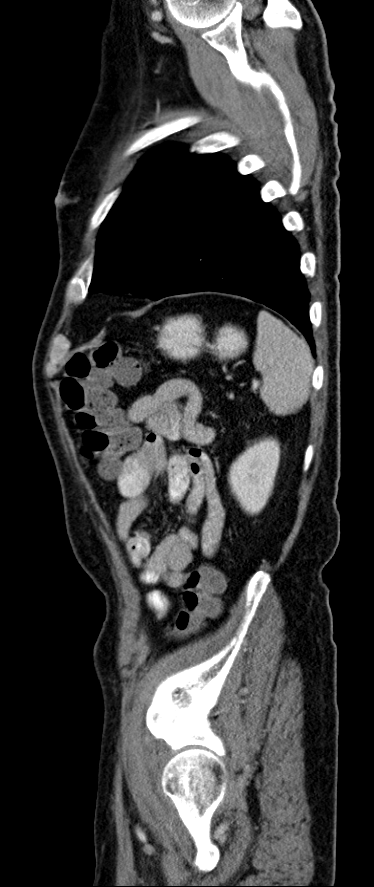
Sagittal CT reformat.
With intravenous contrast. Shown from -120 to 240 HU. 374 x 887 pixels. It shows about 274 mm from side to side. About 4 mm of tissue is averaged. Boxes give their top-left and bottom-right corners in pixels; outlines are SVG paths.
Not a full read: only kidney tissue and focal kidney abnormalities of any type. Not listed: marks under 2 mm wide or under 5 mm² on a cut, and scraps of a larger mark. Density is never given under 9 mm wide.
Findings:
Left kidney tissue: outline M267 439H274L279 444V467L276 479L270 497L263 509L257 513L248 514L234 497L235 494L229 483V473L232 464L248 448Z.
The left kidney shows no marked focal abnormality here.